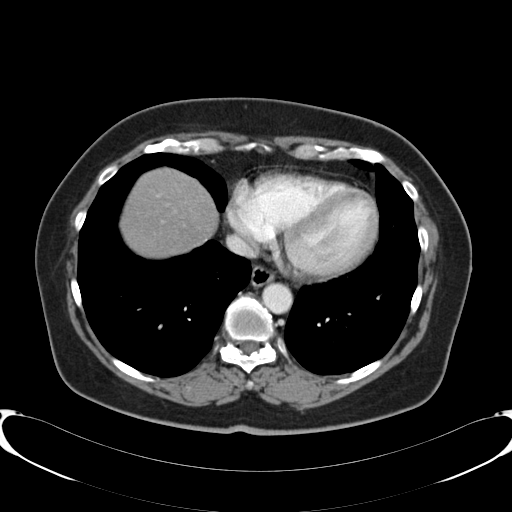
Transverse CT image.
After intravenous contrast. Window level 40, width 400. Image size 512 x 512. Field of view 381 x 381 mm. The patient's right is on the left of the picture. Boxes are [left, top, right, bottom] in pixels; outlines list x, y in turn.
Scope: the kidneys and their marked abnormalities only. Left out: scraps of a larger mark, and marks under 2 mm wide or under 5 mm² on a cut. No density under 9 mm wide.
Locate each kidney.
This slice is about 8 cm above the level of the kidneys and shows no kidney.
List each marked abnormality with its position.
None.